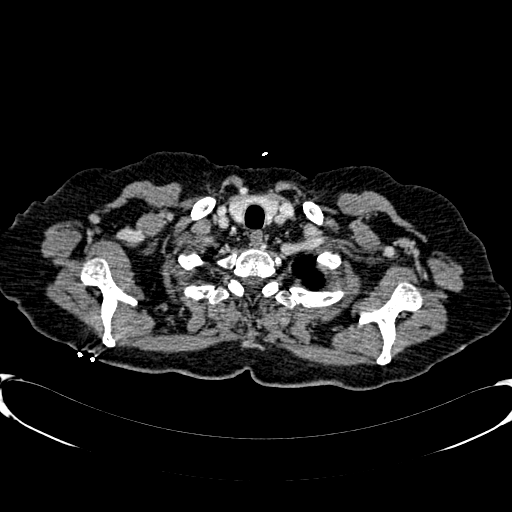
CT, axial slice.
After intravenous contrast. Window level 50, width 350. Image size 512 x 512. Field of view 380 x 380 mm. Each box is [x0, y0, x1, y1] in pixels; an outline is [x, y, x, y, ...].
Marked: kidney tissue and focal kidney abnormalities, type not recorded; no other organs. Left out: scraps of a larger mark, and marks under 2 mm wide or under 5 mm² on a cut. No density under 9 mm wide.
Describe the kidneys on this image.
The slice lies above the level of the kidney, by about 29 cm; no kidney tissue is cut.